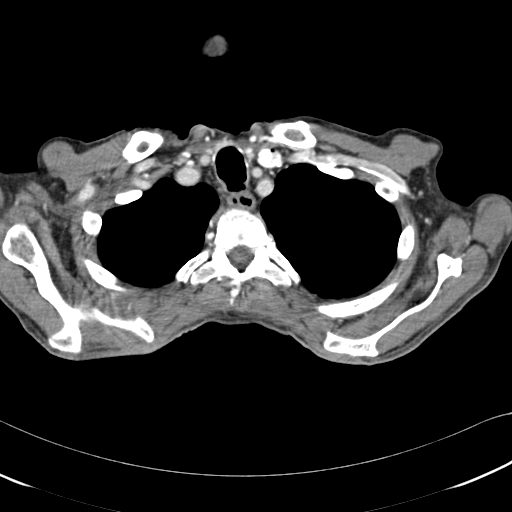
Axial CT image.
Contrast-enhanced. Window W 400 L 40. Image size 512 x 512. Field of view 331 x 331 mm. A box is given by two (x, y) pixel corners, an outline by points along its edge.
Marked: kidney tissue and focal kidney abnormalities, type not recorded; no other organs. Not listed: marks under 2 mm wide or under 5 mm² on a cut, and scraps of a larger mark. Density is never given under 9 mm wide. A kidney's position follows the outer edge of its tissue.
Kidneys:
No kidney is on this slice, which lies roughly 21 cm above the level of the kidneys.